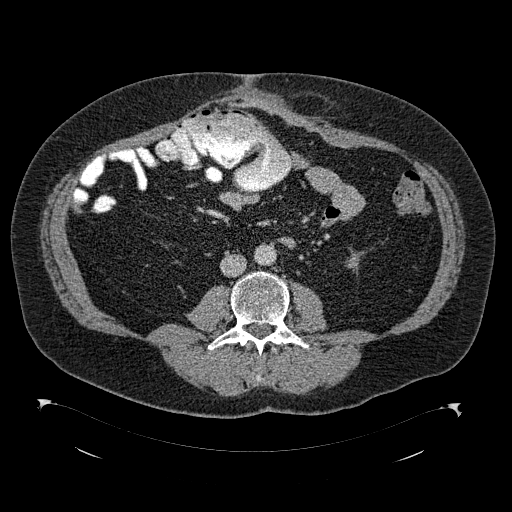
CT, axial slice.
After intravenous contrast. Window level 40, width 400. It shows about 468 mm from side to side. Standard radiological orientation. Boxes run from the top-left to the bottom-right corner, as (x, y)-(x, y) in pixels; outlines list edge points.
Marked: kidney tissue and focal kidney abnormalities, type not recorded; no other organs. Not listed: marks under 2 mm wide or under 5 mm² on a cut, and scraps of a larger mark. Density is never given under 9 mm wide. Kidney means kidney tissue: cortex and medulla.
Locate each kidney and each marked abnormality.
The right kidney is not seen on this cut. The left renal parenchyma is at (342, 252)-(362, 271), at the level of its lower third.
No abnormality is recorded in the left kidney on this cut.